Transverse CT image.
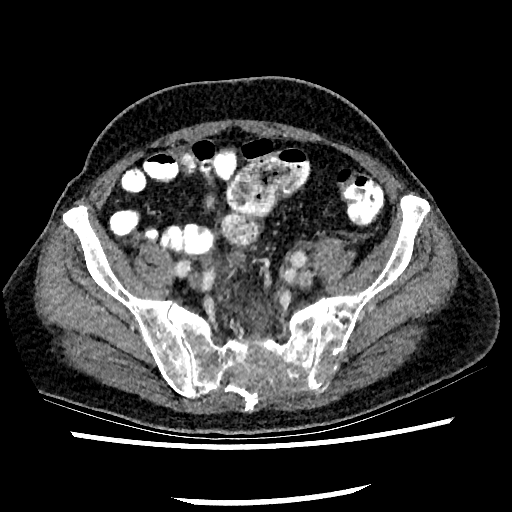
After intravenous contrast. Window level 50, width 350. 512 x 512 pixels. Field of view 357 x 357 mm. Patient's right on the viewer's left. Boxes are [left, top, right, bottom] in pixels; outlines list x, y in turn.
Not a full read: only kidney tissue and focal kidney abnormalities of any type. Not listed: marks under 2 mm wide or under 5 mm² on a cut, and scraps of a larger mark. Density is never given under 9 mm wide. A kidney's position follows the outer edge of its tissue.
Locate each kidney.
The slice lies below the level of the kidneys, by about 4 cm; no kidney tissue is cut.
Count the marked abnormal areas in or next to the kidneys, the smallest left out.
None.